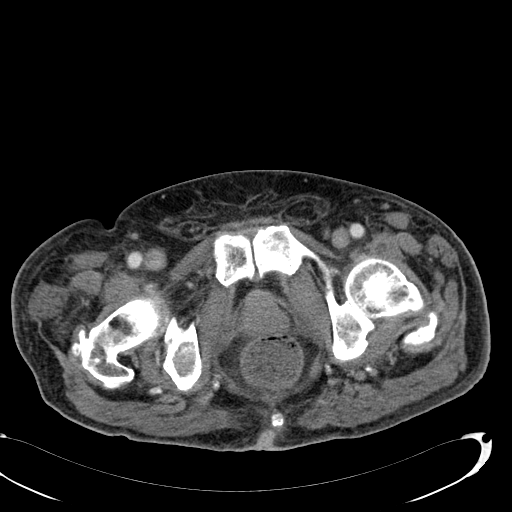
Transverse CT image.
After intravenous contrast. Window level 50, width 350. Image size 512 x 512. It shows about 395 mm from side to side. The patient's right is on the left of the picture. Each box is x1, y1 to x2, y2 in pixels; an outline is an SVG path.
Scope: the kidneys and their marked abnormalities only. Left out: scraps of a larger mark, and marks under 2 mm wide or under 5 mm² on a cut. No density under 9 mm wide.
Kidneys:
No kidney is on this slice, which lies roughly 14 cm below the level of the kidneys.